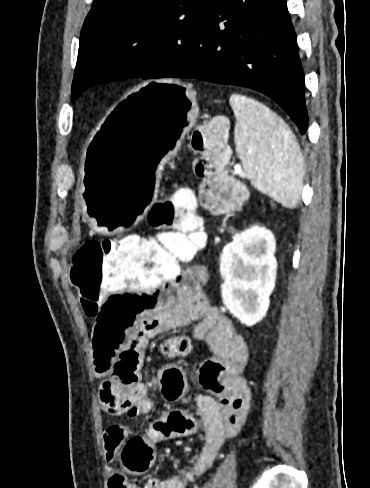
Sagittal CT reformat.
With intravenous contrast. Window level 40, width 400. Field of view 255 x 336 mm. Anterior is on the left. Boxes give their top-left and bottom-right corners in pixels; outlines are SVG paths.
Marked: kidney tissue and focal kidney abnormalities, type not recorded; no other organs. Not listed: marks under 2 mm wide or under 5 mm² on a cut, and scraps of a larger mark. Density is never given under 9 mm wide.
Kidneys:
Left kidney tissue: outline M253 225L263 226L274 235V238L276 240L277 274L276 284L270 297V306L268 308L267 313L264 318L257 324L252 326H245L242 325L222 303V297L220 294L222 277L220 275L219 258L223 247L231 241L234 234Z.